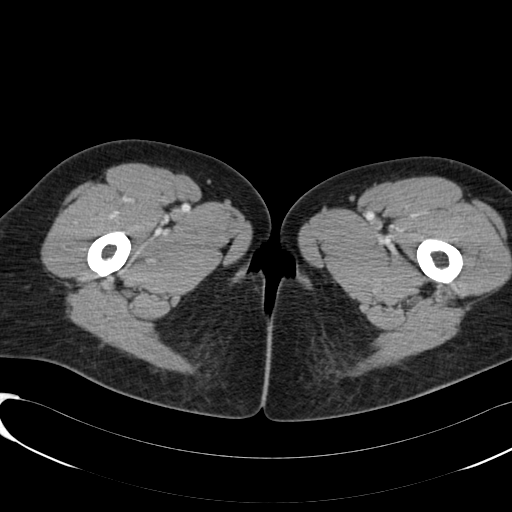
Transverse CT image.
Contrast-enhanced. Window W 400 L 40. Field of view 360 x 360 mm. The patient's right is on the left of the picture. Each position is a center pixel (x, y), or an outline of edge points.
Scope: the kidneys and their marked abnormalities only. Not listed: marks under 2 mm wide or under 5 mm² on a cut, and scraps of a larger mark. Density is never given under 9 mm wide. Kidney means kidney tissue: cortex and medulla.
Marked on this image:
This slice is roughly 26 cm below the level of the kidneys and shows no kidney.